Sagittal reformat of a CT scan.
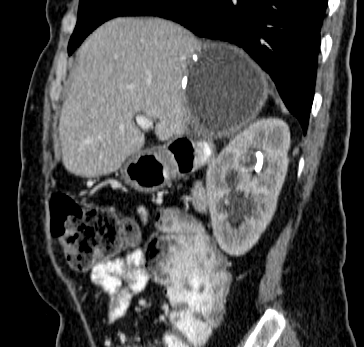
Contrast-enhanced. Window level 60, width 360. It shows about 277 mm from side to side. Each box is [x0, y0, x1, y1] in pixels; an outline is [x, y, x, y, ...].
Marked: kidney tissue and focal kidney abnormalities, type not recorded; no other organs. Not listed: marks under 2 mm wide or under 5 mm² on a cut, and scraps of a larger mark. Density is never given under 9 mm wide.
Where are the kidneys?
Right kidney [204, 116, 293, 259].
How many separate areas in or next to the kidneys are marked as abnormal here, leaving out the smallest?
None.
The right kidney shows no marked focal lesion here.